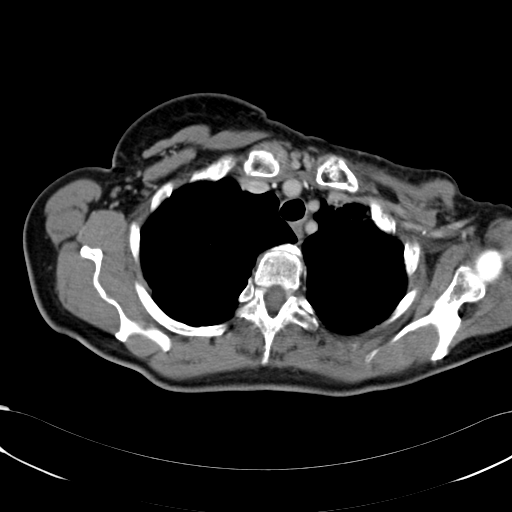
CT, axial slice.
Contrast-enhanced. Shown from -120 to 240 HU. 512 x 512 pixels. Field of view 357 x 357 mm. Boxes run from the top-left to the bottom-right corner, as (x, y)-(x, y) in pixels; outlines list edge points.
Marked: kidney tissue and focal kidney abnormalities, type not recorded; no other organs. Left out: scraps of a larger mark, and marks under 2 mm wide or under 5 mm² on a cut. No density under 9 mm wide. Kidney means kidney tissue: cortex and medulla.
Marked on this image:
This slice is roughly 25 cm above the level of the kidneys and shows no kidney.